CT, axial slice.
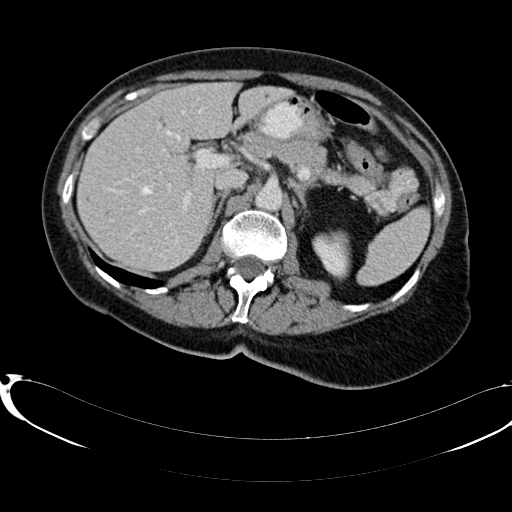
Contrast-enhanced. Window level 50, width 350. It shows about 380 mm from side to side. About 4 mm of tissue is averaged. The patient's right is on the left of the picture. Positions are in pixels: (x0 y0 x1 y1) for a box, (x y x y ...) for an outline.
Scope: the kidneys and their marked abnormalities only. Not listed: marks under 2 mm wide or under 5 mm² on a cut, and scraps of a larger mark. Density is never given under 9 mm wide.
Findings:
No right kidney on this image. The left renal parenchyma is at (311 232 352 280); the slice crosses its upper pole.
No lesion is recorded in the left kidney on this cut.